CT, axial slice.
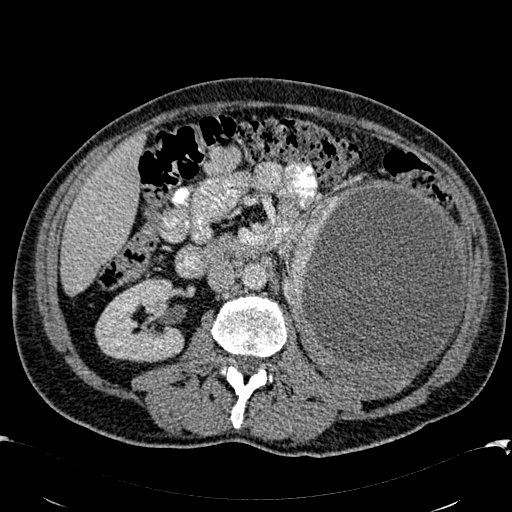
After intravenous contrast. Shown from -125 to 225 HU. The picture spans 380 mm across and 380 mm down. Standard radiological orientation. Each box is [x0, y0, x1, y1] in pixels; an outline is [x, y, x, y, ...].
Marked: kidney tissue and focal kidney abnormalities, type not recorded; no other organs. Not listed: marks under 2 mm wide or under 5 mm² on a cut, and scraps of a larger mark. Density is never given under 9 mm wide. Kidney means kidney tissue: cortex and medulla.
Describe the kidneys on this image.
Right kidney tissue: [92, 277, 185, 361], at the level of its middle third. Left kidney tissue: outline [365, 183, 369, 184, 351, 195, 341, 202, 333, 210, 313, 241, 306, 258, 302, 278, 301, 306, 304, 316, 317, 341, 321, 346, 334, 357, 347, 363, 364, 367, 391, 367, 425, 362, 425, 365, 403, 390, 393, 395, 385, 397, 356, 397, 354, 396, 354, 394, 336, 383, 319, 368, 310, 356, 293, 322, 288, 302, 286, 297, 284, 296, 283, 285, 287, 275, 288, 279, 289, 275, 289, 261, 296, 241, 317, 206, 325, 198, 347, 186].
138 by 122 mm focal lesion of the left kidney, outline [370, 184, 399, 184, 407, 186, 420, 193, 446, 216, 457, 235, 461, 245, 463, 254, 463, 269, 466, 281, 466, 293, 464, 303, 462, 305, 462, 313, 460, 314, 458, 321, 452, 332, 452, 335, 450, 336, 450, 339, 447, 343, 445, 342, 425, 362, 392, 367, 363, 367, 346, 363, 333, 357, 321, 347, 317, 342, 302, 311, 302, 277, 306, 257, 313, 240, 329, 214, 340, 202, 359, 189]; about 15 HU inside, close to water in density.
No focal abnormality is marked in the right kidney on this image.